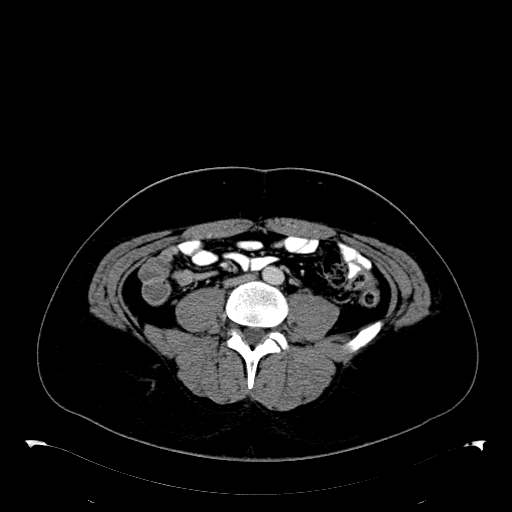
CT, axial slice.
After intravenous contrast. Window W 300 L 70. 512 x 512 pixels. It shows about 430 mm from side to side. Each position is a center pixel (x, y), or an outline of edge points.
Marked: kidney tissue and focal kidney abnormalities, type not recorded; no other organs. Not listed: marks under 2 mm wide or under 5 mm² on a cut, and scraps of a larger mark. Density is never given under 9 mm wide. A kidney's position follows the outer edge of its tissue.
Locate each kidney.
The slice lies below the level of the kidneys, by about 4 cm; no kidney tissue is cut.
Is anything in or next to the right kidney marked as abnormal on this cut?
No.
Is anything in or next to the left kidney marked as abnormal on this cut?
No.